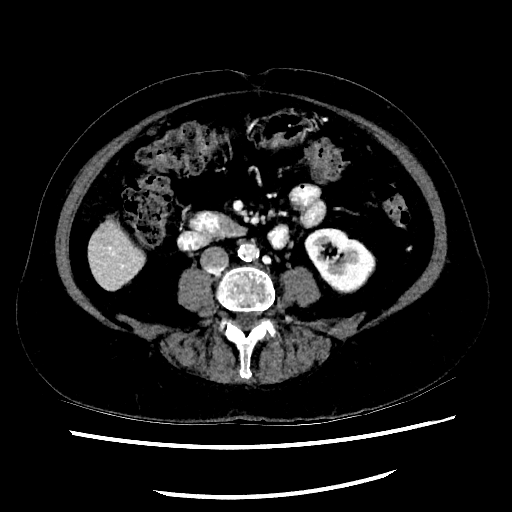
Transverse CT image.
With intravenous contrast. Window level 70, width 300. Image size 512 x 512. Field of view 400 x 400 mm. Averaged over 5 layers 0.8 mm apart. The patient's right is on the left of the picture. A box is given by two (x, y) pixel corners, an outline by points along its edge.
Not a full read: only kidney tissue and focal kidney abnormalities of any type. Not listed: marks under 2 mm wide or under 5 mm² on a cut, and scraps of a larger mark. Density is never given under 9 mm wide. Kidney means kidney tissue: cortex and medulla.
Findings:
No right kidney on this image. Left kidney (303, 226)-(376, 293), cut through its lower pole.
The left kidney shows no marked lesion here.